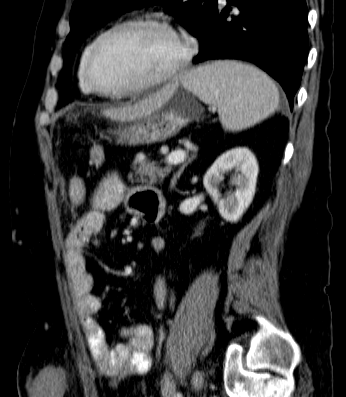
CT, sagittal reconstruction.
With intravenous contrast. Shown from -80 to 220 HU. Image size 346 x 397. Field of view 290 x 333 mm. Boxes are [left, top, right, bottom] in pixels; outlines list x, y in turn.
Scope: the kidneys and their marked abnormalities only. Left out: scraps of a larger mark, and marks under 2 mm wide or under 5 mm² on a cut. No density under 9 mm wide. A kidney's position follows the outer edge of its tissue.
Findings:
Left kidney tissue: [202, 145, 260, 224].
Area marked in the left renal sinus, at [194, 221, 212, 225]; only its edge is cut here; lesion or part of the collecting system, not told apart.